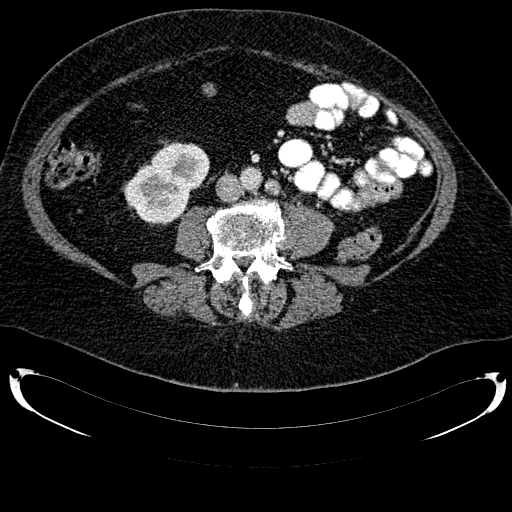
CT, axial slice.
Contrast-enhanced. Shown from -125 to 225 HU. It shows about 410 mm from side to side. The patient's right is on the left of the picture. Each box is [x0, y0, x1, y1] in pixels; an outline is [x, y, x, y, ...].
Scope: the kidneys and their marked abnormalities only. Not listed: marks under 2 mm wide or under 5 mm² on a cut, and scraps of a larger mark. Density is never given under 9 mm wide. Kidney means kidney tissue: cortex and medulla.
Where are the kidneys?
Right kidney tissue: [123, 141, 211, 222]. The left kidney is absent.
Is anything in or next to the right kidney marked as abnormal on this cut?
No. No focal lesion is recorded in the right kidney on this cut.
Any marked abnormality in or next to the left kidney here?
No.